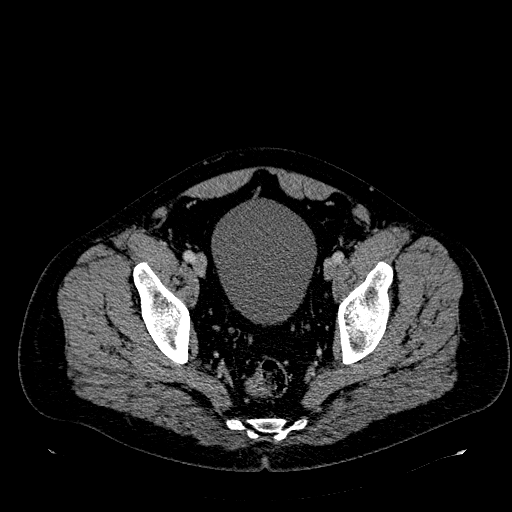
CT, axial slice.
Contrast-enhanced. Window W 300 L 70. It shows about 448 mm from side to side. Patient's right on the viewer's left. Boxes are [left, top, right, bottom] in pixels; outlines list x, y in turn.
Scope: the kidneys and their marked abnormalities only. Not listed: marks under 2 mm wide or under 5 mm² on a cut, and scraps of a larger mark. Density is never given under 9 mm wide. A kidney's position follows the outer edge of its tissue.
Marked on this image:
This slice is about 17 cm below the level of the kidneys and shows no kidney.